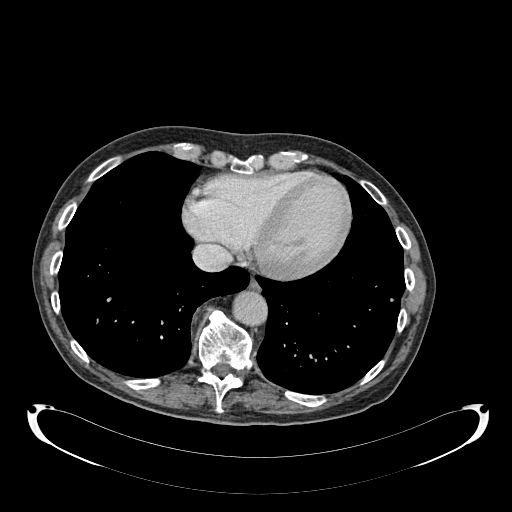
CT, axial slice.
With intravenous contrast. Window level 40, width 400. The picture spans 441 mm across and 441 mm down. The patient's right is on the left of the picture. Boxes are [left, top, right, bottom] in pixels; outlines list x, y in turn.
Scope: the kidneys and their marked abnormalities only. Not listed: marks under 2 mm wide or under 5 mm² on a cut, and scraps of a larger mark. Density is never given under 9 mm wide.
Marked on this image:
This slice is roughly 5 cm above the level of the kidneys and shows no kidney.